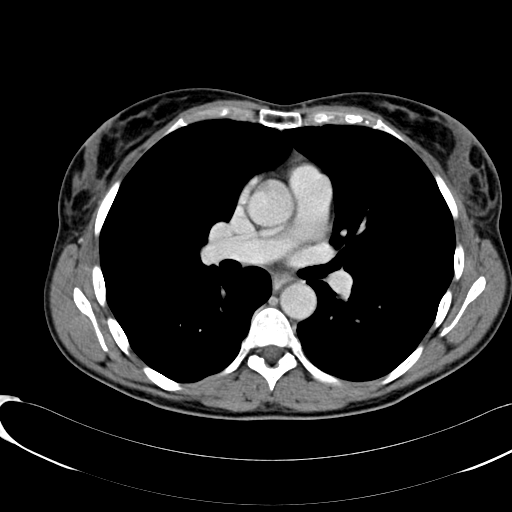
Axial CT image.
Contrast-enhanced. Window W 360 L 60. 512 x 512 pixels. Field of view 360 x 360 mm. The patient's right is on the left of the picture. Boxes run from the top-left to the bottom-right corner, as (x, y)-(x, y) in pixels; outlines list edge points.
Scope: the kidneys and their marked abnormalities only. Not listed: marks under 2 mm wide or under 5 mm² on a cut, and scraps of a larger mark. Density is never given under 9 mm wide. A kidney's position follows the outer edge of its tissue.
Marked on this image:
This slice is roughly 12 cm above the level of the kidneys and shows no kidney.